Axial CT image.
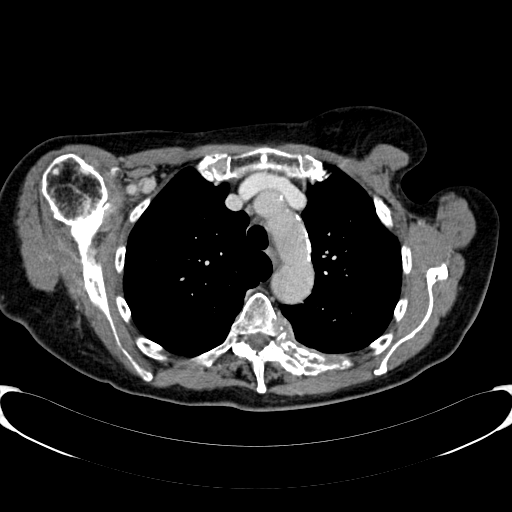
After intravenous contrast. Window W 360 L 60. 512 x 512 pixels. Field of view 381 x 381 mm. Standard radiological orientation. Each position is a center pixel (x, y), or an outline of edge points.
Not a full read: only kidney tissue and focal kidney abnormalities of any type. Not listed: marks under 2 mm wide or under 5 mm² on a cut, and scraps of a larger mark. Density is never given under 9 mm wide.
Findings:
No kidney is on this slice, which lies roughly 15 cm above the level of the kidneys.